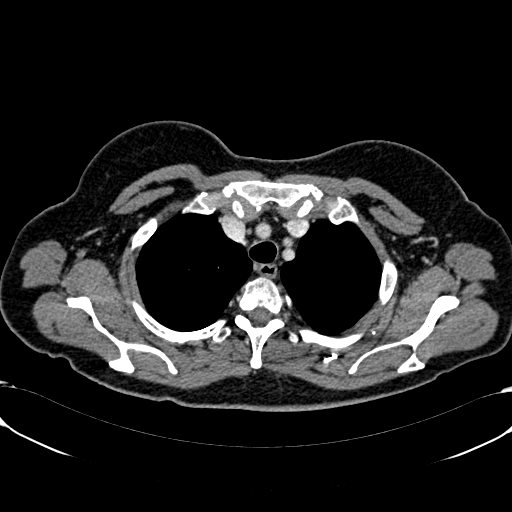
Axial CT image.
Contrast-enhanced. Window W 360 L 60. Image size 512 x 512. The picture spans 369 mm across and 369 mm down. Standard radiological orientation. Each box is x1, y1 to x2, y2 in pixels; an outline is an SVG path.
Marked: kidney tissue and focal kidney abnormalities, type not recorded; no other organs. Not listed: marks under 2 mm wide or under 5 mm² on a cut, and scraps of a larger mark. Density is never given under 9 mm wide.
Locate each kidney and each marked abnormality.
This slice is roughly 21 cm above the level of the kidneys and shows no kidney.